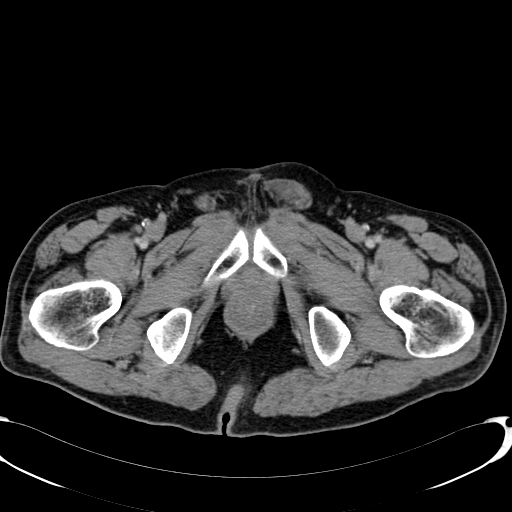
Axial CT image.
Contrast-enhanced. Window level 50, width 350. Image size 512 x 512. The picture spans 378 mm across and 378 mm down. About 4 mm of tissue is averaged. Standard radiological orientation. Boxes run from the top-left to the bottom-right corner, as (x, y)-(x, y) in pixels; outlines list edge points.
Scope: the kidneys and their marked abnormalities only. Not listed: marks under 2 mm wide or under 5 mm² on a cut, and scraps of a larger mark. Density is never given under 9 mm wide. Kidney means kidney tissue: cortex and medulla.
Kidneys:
No kidney is on this slice, which lies about 18 cm below the level of the kidneys.